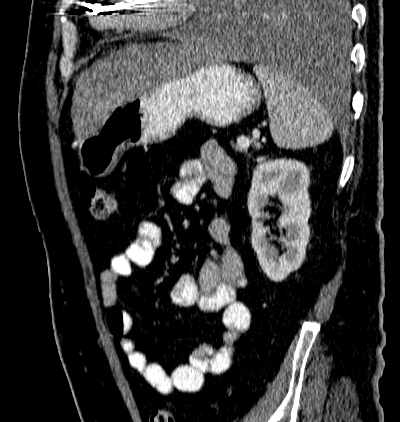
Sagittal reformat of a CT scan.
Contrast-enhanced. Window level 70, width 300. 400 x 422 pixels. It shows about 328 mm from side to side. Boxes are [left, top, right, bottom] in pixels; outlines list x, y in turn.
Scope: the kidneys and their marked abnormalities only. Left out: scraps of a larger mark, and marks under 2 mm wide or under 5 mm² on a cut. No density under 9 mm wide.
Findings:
Left kidney tissue: outline [277, 159, 291, 159, 294, 161, 300, 161, 308, 168, 308, 193, 309, 198, 311, 200, 311, 217, 309, 219, 308, 224, 311, 235, 309, 237, 306, 256, 304, 257, 301, 267, 292, 272, 282, 282, 275, 283, 265, 276, 259, 265, 257, 255, 253, 250, 251, 243, 252, 219, 248, 212, 247, 201, 248, 194, 251, 189, 254, 170, 258, 165, 264, 161, 274, 161].